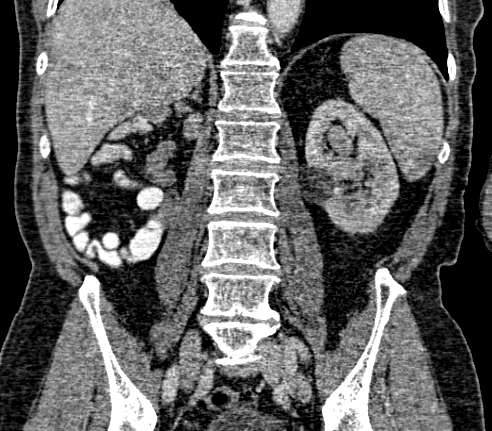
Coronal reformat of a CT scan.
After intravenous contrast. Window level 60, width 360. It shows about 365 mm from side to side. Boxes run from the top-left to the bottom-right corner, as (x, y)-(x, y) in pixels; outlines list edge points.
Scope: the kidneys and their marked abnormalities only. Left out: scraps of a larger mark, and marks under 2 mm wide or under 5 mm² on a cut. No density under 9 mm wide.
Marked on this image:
The right kidney is not seen on this cut. Left kidney tissue: outline (330, 99) (341, 99) (346, 101) (355, 108) (380, 133) (395, 164) (397, 179) (399, 181) (399, 191) (396, 201) (382, 223) (374, 230) (368, 233) (360, 233) (352, 235) (345, 232) (334, 224) (326, 211) (318, 204) (324, 202) (332, 196) (335, 182) (326, 171) (313, 166) (309, 166) (306, 157) (306, 141) (308, 130) (315, 110).
The left kidney has a focal lesion of 29 x 28 mm, medial middle third, at (295, 165)-(336, 204); average density -25 HU, lower than the kidney tissue beside it (about 85 HU).